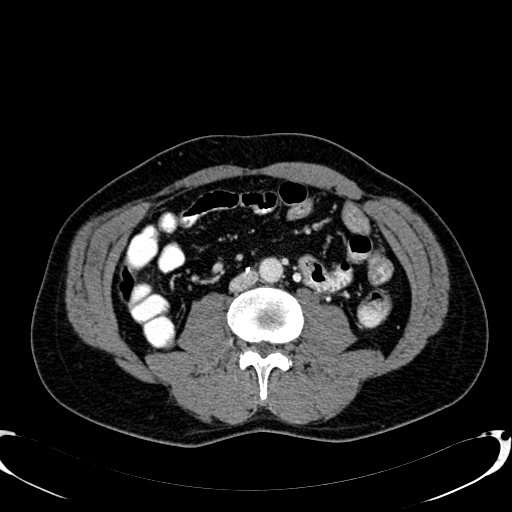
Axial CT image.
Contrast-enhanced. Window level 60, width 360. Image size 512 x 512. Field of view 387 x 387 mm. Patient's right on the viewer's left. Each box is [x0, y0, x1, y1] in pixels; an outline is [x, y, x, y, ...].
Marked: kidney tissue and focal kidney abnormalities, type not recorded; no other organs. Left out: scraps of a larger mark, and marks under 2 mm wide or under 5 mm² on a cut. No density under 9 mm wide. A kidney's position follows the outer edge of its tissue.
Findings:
The slice lies below the level of the kidney, by roughly 3 cm; no kidney tissue is cut.